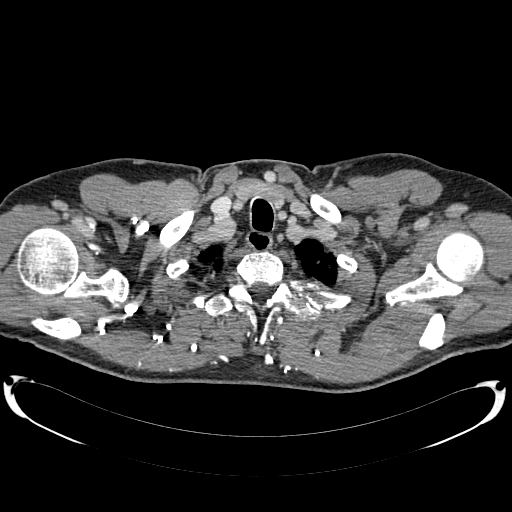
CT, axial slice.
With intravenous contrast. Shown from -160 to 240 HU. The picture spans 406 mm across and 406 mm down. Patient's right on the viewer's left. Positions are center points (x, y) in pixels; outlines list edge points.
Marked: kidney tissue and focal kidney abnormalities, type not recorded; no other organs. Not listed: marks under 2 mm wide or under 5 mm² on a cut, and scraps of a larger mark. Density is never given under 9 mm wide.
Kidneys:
No kidney is on this slice, which lies roughly 29 cm above the level of the kidneys.